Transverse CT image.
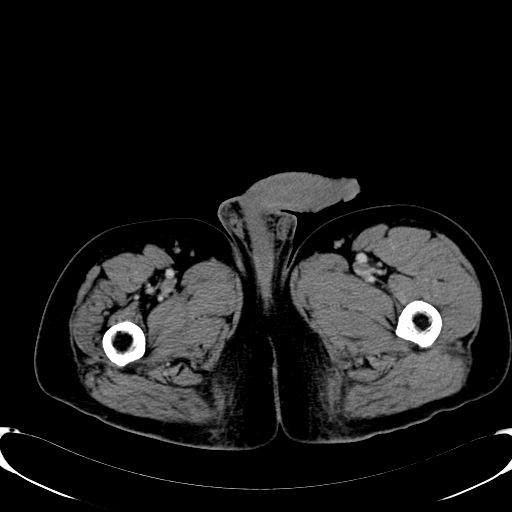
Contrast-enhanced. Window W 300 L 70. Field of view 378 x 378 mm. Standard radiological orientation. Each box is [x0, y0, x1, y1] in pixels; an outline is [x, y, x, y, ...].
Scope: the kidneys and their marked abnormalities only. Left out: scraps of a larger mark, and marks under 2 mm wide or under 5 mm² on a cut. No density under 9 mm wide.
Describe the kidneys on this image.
The slice lies below the level of the kidney, by roughly 23 cm; no kidney tissue is cut.